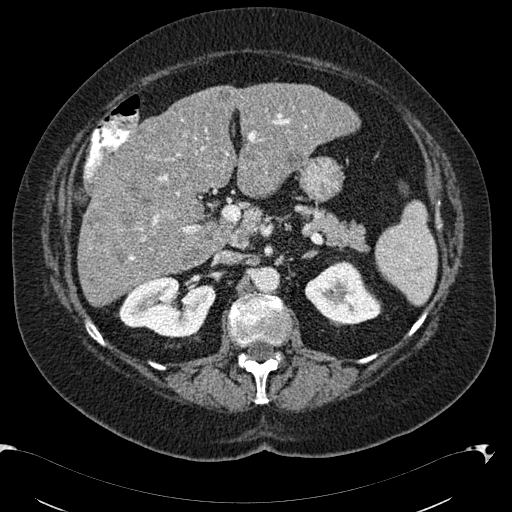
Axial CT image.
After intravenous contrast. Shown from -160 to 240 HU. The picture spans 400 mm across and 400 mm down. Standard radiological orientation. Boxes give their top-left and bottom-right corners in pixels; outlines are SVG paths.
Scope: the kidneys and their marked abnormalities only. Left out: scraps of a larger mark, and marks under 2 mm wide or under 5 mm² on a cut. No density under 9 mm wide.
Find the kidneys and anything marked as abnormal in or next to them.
Right kidney tissue: outline M163 279L175 280L178 284L177 296L175 297V300L172 304V309L176 312H179L180 314H182L184 308L186 307L184 298L187 296L189 292H191L193 289L201 287L202 285H210L212 287V290L215 293V301L209 309V311L207 312L204 324L201 326V328L198 330L196 334L190 335L189 337H169L168 335L157 334L154 330L148 329L145 326H129L125 324L121 319L120 311L125 301L127 300L129 294L135 291L141 285L149 283V281Z, at the level of its interpolar region. Left kidney tissue: outline M339 264L351 265L357 271L358 275L360 276L362 286L379 305L378 316L358 324L335 323L328 317L321 314L319 309L307 297V295L305 294L307 284L315 279L317 276L322 274L324 271Z, at the level of its upper pole.
No focal lesion is recorded in the right kidney on this cut.